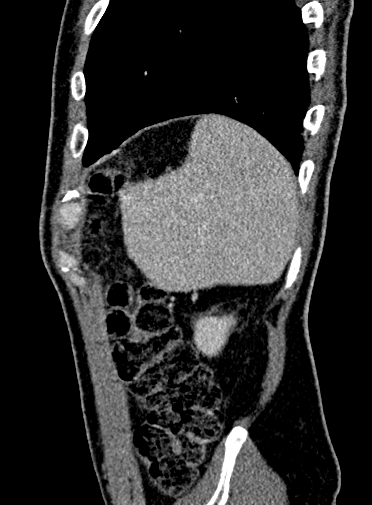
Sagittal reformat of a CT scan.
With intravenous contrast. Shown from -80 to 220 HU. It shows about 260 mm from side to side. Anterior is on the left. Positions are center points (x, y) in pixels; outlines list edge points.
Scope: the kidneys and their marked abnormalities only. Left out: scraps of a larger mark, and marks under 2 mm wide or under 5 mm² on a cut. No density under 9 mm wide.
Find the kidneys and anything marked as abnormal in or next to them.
Left kidney tissue: outline (211, 310) (216, 311) (218, 314) (231, 314) (236, 318) (236, 324) (229, 335) (228, 341) (219, 354) (214, 357) (206, 357) (197, 350) (195, 340) (193, 338) (193, 329) (195, 327) (195, 322) (197, 318) (201, 314).
No abnormality is recorded in the left kidney on this cut.